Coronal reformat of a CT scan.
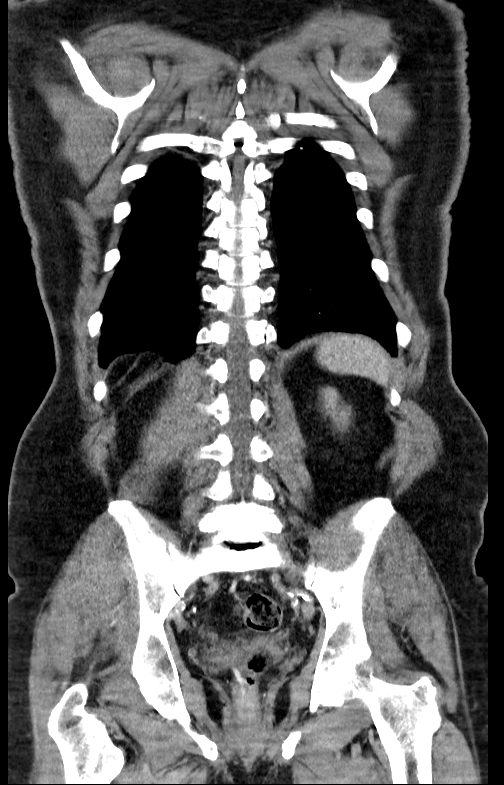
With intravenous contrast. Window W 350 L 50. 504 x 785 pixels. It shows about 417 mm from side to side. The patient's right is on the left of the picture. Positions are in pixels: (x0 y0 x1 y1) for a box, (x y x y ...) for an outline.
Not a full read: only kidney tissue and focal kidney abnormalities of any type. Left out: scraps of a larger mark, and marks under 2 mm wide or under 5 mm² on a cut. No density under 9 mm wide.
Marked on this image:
The right kidney is not seen on this cut. Left kidney (319 388 353 431).
No focal abnormality is recorded in the left kidney on this cut.